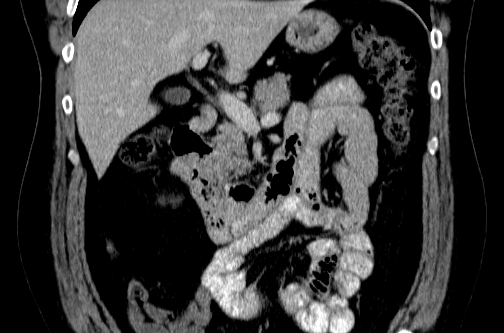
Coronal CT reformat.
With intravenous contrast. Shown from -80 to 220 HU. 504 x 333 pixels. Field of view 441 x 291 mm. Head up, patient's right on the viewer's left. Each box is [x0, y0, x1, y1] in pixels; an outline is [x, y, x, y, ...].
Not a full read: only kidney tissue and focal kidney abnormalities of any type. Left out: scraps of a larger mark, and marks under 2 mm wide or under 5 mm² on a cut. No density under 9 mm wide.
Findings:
No right kidney tissue is outlined on this cut, only the focal abnormality. The left kidney is not seen on this cut.
Focal abnormality of the right kidney, at [156, 200, 164, 204]; seen only at its margin on this cut.